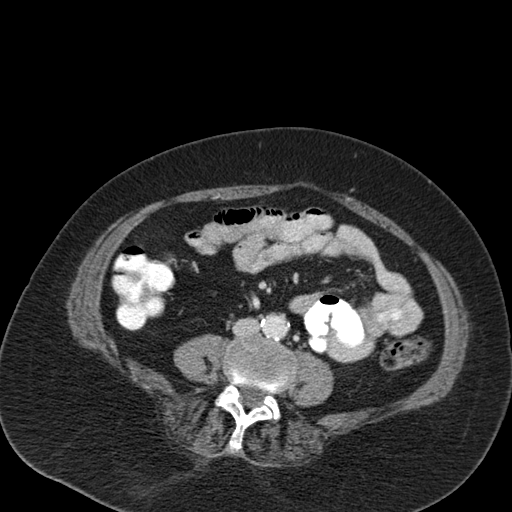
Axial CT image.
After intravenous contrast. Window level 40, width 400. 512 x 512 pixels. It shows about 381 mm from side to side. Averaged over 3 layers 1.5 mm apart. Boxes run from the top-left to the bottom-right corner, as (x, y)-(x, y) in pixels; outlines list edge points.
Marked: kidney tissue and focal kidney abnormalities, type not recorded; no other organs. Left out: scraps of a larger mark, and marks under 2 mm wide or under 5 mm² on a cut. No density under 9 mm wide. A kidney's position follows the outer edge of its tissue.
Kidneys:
The slice lies below the level of the kidneys, by less than 3 cm; no kidney tissue is cut.